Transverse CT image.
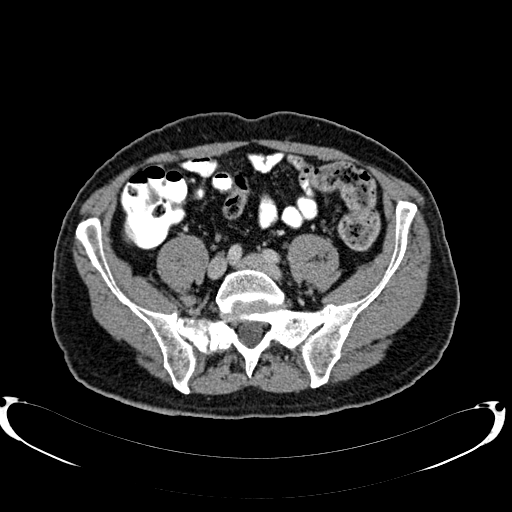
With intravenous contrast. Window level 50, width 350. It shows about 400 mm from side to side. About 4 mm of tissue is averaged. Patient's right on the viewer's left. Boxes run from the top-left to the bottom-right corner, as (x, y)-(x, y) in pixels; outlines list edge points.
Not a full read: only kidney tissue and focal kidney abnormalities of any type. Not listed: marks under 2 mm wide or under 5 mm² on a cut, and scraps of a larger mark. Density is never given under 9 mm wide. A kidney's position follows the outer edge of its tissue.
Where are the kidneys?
No kidney is on this slice, which lies about 6 cm below the level of the kidneys.
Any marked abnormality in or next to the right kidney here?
No.
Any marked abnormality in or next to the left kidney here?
No.